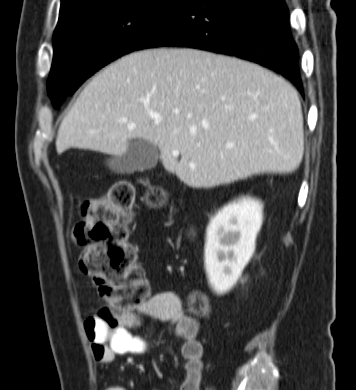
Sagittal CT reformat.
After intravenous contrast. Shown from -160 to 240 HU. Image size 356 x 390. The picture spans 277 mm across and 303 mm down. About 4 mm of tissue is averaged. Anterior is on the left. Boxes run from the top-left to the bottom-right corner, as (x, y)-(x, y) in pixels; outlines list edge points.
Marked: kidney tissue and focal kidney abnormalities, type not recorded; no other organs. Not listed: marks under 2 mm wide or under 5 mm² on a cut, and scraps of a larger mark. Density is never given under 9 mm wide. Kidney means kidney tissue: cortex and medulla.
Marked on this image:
The right renal parenchyma is at (202, 195)-(265, 297).
Focal abnormality of the right kidney, posterior lower pole, 0.7 x 0.5 cm, at (238, 273)-(247, 284).